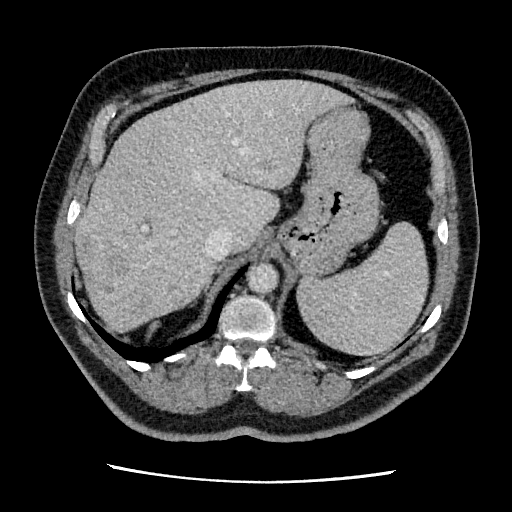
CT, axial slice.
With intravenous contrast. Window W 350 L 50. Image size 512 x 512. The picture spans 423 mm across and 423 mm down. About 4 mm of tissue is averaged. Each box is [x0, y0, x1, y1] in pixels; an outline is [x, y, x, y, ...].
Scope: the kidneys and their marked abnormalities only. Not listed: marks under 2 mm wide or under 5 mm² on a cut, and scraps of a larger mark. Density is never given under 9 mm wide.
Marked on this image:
The slice lies above the level of the kidneys, by less than 3 cm; no kidney tissue is cut.